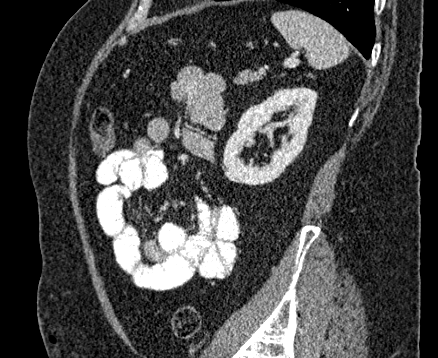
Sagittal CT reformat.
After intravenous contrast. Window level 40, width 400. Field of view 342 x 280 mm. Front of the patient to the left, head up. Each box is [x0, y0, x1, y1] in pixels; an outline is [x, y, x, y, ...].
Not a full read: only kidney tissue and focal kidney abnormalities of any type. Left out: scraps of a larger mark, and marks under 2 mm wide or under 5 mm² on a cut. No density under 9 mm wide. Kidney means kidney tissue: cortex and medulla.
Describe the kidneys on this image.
The left renal parenchyma is at [222, 85, 318, 187].
| Finding and side | Description | Size on this cut | Attenuation | Position |
|---|---|---|---|---|
| abnormality, left kidney | anterior lower pole | 0.6 x 0.3 cm | - | [222, 164, 229, 173] |